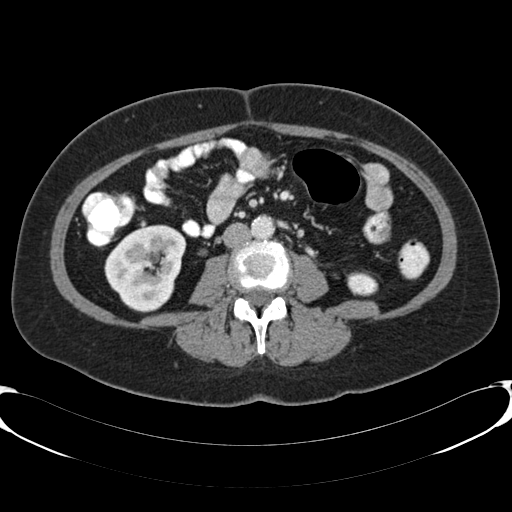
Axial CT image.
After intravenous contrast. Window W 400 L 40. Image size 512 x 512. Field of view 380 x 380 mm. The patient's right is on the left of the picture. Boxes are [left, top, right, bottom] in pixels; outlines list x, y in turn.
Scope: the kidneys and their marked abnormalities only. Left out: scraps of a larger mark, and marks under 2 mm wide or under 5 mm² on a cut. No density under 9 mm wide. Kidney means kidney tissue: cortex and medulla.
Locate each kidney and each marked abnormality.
Right kidney [103, 223, 188, 315]; the slice crosses its lower pole. The left kidney is absent.
The right kidney shows no marked abnormality here.